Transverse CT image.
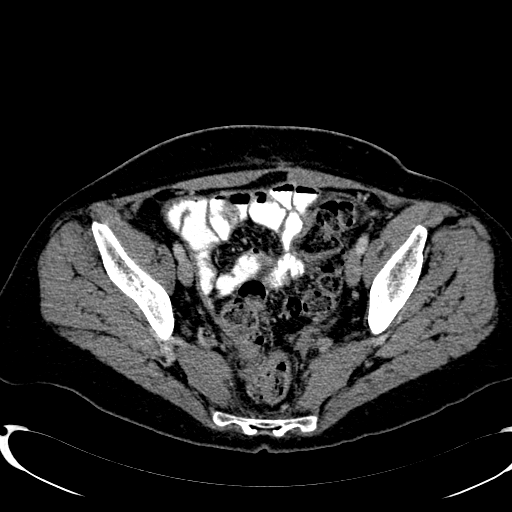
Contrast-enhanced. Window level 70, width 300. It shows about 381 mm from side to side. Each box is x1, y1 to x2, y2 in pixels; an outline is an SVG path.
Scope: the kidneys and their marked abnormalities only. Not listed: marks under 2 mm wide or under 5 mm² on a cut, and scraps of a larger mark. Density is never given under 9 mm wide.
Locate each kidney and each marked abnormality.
The slice lies below the level of the kidneys, by about 11 cm; no kidney tissue is cut.